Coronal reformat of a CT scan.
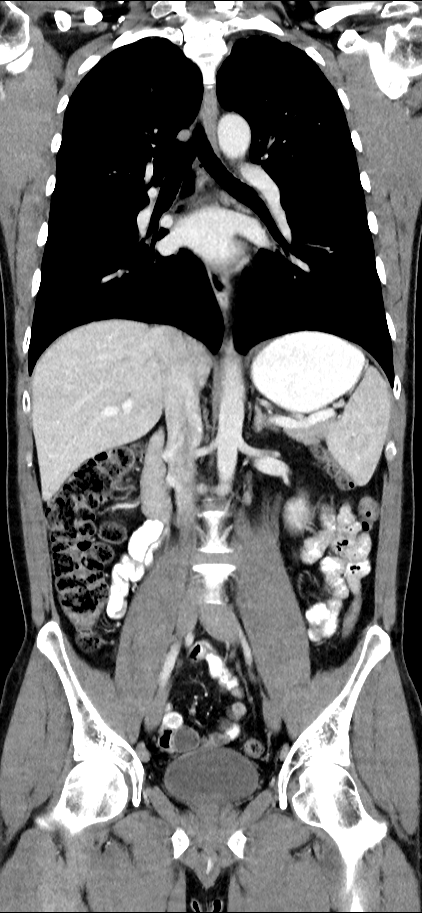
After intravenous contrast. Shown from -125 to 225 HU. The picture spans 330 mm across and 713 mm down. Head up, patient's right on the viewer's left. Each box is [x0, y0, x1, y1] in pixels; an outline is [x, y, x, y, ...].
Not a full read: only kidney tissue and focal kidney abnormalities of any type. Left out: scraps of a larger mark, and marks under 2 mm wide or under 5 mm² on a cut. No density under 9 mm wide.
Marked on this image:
The right kidney is not seen on this cut. The left renal parenchyma is at [283, 499, 311, 531].
No focal lesion is recorded in the left kidney on this cut.